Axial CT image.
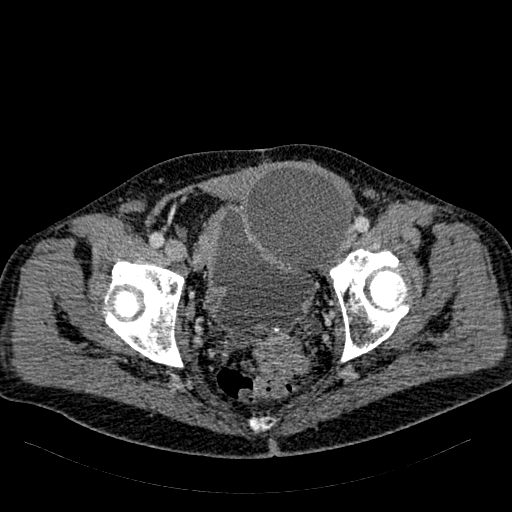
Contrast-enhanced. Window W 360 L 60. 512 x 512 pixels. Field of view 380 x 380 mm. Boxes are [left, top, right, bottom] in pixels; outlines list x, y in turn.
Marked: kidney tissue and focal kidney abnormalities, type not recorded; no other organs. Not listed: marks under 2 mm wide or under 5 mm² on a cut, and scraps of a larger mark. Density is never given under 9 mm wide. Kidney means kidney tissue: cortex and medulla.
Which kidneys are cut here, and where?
The slice lies below the level of the kidneys, by roughly 15 cm; no kidney tissue is cut.
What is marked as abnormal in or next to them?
None.